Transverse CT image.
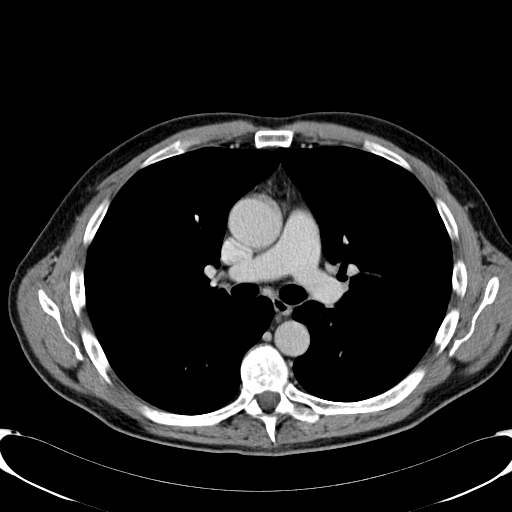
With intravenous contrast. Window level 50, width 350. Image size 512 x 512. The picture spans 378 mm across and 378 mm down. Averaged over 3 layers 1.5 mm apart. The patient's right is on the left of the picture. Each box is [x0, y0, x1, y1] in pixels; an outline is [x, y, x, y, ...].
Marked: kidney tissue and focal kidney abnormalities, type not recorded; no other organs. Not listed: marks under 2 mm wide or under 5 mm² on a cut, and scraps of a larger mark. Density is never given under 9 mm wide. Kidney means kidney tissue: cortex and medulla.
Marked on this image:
The slice lies above the level of the kidney, by about 17 cm; no kidney tissue is cut.